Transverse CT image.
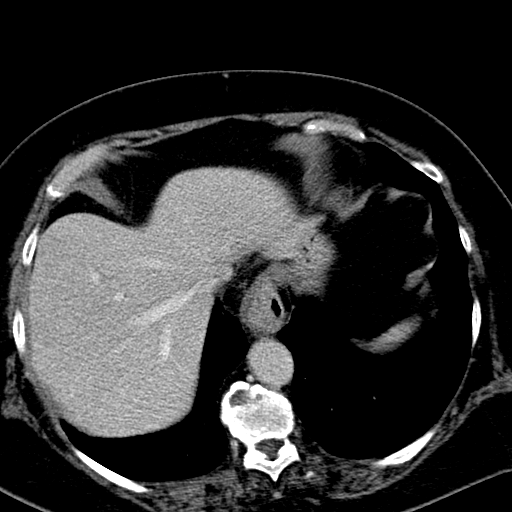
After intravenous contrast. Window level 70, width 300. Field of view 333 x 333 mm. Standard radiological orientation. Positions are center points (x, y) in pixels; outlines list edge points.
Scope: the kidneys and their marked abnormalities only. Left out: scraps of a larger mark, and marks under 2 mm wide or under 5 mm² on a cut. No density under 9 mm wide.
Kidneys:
The slice lies above the level of the kidneys, by roughly 5 cm; no kidney tissue is cut.